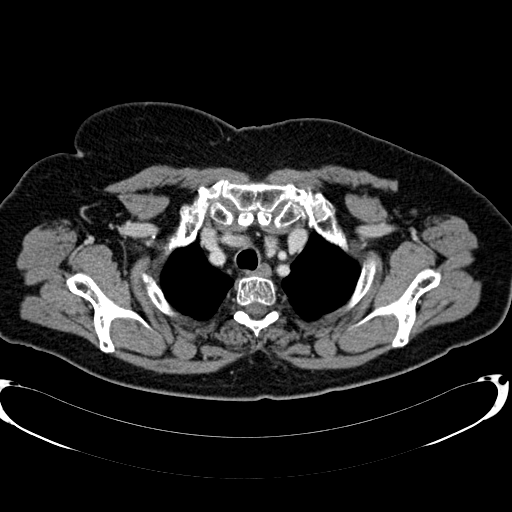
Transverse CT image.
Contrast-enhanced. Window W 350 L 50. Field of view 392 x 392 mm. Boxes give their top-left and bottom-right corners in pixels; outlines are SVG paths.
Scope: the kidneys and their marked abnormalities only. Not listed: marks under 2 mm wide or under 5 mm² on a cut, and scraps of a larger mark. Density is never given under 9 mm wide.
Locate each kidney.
This slice is roughly 20 cm above the level of the kidneys and shows no kidney.
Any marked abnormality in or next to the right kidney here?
No.
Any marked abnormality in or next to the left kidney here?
No.